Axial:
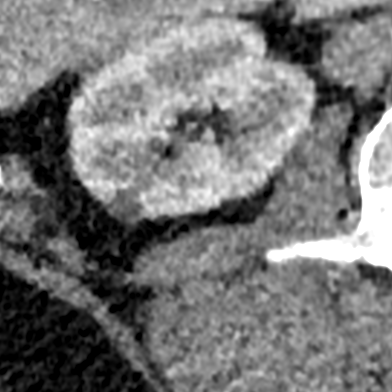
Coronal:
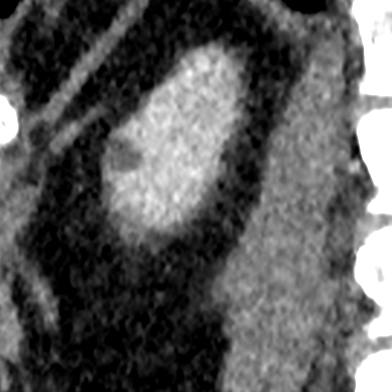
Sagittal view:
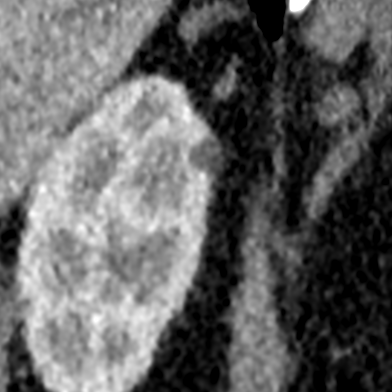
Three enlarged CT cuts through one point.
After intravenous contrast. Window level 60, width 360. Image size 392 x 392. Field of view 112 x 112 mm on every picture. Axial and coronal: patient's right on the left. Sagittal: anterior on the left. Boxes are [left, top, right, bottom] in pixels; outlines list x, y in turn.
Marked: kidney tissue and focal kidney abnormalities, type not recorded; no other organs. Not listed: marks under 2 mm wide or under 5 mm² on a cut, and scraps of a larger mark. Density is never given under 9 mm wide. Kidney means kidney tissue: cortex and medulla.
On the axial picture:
Right kidney tissue: outline [216, 17, 237, 20, 256, 30, 264, 42, 267, 57, 273, 64, 295, 68, 309, 79, 313, 85, 313, 111, 309, 124, 279, 168, 256, 192, 243, 197, 231, 198, 216, 209, 211, 209, 208, 212, 191, 212, 188, 215, 142, 218, 142, 205, 137, 200, 136, 192, 132, 189, 121, 190, 106, 203, 81, 179, 71, 154, 71, 114, 77, 94, 93, 73, 139, 40, 162, 33, 173, 27, 187, 26].
- 10 x 9 mm lesion of the right kidney, posterolateral part, at [106, 187, 145, 223]; about 25 HU inside, lower than the kidney tissue beside it (about 115 HU).
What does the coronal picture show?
Right kidney tissue: outline [202, 48, 222, 49, 235, 62, 241, 81, 238, 112, 229, 131, 212, 198, 197, 217, 179, 226, 173, 226, 158, 232, 146, 232, 139, 235, 128, 234, 118, 227, 114, 217, 113, 201, 108, 189, 107, 169, 109, 166, 120, 172, 132, 170, 139, 164, 141, 156, 128, 141, 116, 141, 115, 137, 124, 125, 146, 105, 182, 60].
The right kidney has a lesion of 10 x 9 mm, lateral part, at [107, 138, 144, 174].
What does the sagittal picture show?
Right kidney tissue: outline [137, 79, 162, 79, 178, 84, 215, 139, 211, 142, 202, 142, 189, 155, 189, 158, 195, 166, 211, 173, 213, 176, 209, 189, 209, 212, 203, 240, 203, 257, 195, 263, 191, 279, 168, 326, 161, 335, 145, 371, 129, 391, 53, 391, 44, 384, 40, 376, 28, 341, 25, 295, 20, 277, 26, 197, 33, 179, 59, 143, 100, 100, 118, 86].
- The right kidney has a lesion of 10 x 9 mm, posterior part, at [187, 138, 224, 175].
Axial [106, 187, 145, 223], coronal [107, 138, 144, 174] and sagittal [187, 138, 224, 175] show the same lesion: right kidney, posterolateral part, at the junction of the interpolar region and upper pole, transverse 10 mm, AP 9 mm, craniocaudal 9 mm.